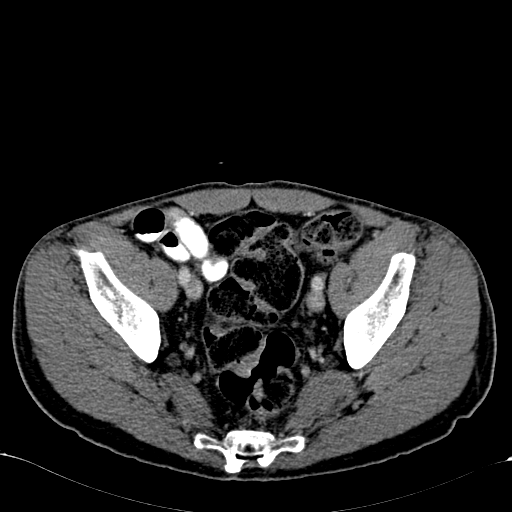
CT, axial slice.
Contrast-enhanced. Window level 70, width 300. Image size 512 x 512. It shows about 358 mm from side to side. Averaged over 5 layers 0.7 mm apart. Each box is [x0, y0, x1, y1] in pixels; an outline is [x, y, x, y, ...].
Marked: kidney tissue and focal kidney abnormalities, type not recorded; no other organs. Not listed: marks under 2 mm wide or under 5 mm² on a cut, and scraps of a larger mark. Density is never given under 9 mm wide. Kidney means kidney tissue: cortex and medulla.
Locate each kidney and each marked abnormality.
No kidney is on this slice, which lies about 12 cm below the level of the kidney.